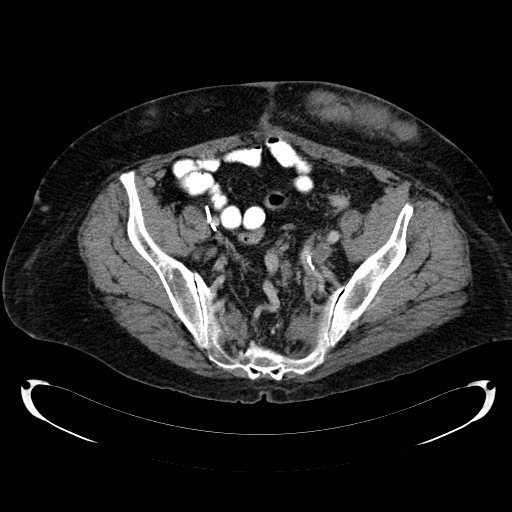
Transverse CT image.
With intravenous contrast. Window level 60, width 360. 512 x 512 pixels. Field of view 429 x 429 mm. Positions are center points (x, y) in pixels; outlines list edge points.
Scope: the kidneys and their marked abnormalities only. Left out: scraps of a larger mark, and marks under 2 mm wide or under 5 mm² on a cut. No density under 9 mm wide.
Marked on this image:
No kidney is on this slice, which lies roughly 11 cm below the level of the kidney.